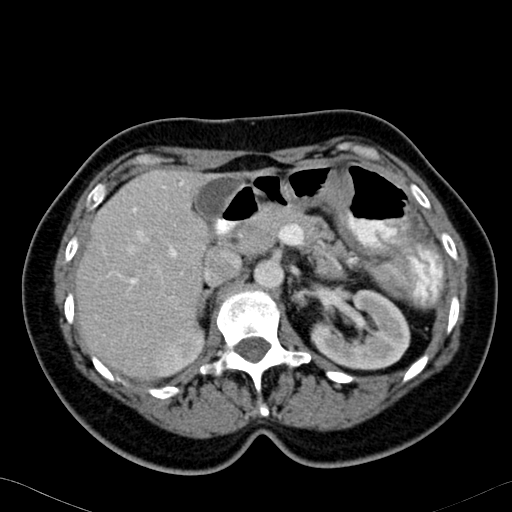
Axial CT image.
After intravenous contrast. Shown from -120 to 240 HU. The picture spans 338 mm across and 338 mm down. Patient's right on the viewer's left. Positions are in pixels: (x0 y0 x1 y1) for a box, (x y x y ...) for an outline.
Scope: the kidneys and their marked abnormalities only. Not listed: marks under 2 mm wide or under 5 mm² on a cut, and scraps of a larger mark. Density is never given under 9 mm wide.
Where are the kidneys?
Right kidney tissue: outline (186 328 199 328 204 331 204 346 202 351 193 363 177 374 168 377 160 376 157 370 158 353 174 342 178 334 183 329); the slice crosses its upper pole. Left kidney tissue: outline (359 290 372 291 387 299 400 311 409 329 409 345 403 356 395 363 383 369 356 369 334 362 317 348 313 339 314 328 319 325 326 325 332 332 339 336 342 340 352 341 355 344 359 345 361 345 367 341 368 338 377 330 377 327 373 321 372 316 366 311 358 309 356 306 355 295), cut through its interpolar region.
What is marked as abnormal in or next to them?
No abnormality is recorded in either kidney on this cut.